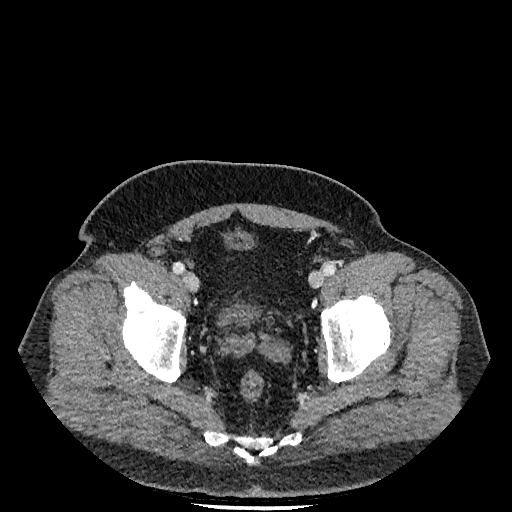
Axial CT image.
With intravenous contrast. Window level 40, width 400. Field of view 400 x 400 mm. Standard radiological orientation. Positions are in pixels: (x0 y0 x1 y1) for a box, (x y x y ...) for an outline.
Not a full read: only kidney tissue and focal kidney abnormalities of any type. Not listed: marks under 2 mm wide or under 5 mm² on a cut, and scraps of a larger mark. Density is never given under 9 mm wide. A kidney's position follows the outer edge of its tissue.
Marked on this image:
The slice lies below the level of the kidney, by about 13 cm; no kidney tissue is cut.